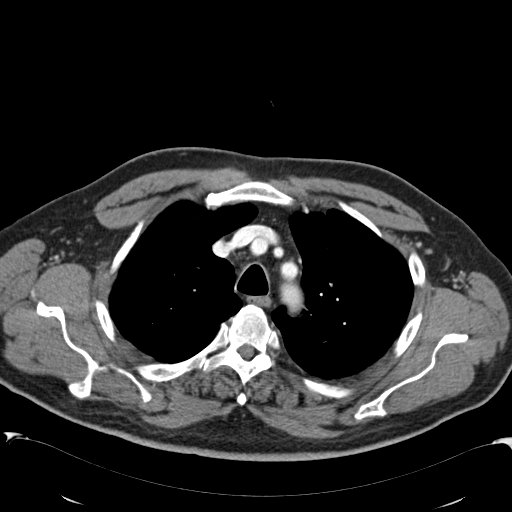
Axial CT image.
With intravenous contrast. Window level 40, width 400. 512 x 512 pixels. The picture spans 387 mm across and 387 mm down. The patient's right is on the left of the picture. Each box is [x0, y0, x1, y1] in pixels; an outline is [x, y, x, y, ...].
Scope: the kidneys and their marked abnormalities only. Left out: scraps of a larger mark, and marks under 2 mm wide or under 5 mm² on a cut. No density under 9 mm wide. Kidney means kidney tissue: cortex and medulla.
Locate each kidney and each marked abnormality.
The slice lies above the level of the kidneys, by roughly 20 cm; no kidney tissue is cut.